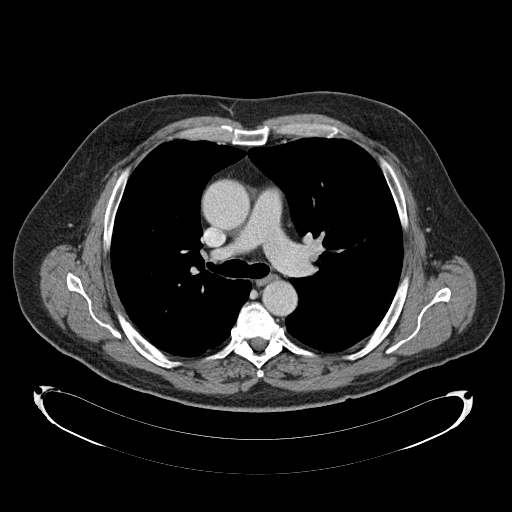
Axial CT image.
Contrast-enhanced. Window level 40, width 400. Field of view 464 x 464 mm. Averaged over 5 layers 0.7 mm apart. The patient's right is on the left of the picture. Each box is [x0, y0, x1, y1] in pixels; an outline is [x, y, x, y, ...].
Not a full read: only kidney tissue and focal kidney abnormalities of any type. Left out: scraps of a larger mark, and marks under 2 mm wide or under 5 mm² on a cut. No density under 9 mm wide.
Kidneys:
This slice is roughly 17 cm above the level of the kidneys and shows no kidney.